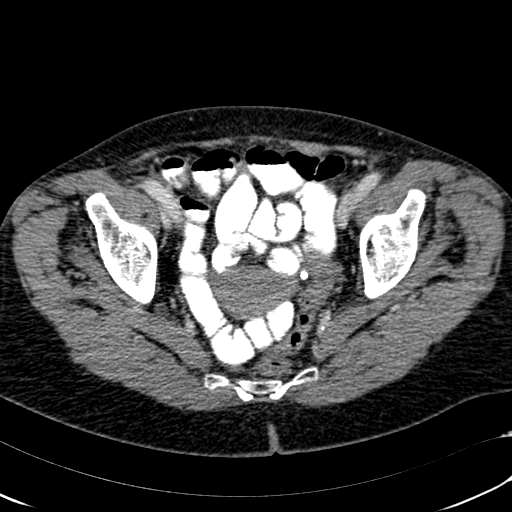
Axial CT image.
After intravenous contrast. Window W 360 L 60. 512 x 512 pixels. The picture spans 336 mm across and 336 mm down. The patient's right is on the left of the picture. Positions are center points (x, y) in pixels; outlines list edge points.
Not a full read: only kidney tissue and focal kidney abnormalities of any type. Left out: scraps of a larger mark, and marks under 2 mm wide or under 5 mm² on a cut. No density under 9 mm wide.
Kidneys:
The slice lies below the level of the kidneys, by roughly 13 cm; no kidney tissue is cut.